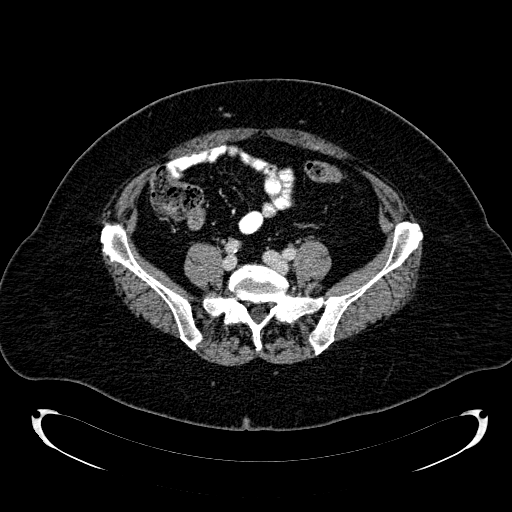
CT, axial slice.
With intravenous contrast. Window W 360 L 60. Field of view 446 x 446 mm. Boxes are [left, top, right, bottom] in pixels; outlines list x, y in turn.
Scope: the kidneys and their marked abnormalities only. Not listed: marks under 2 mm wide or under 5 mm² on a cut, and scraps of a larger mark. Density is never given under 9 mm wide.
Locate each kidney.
The slice lies below the level of the kidneys, by roughly 5 cm; no kidney tissue is cut.
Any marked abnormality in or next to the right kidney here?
No.
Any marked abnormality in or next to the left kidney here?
No.